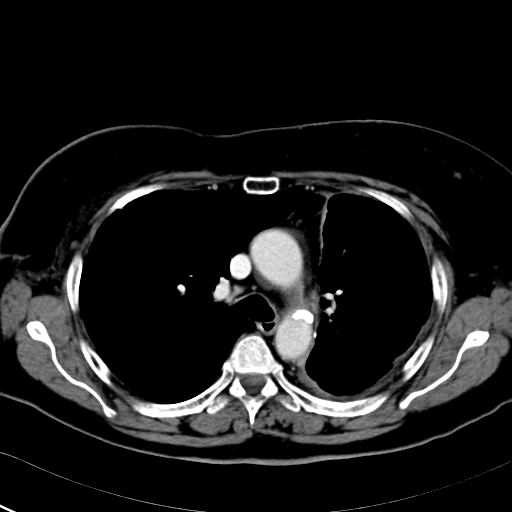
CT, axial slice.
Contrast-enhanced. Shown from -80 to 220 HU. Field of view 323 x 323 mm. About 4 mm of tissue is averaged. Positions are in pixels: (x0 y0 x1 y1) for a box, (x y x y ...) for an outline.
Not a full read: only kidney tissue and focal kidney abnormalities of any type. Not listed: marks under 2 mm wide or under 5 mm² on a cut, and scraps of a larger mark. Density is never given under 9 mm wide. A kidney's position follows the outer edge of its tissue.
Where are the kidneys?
This slice is about 18 cm above the level of the kidneys and shows no kidney.
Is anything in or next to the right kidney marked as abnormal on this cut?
No.
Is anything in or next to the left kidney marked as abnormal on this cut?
No.